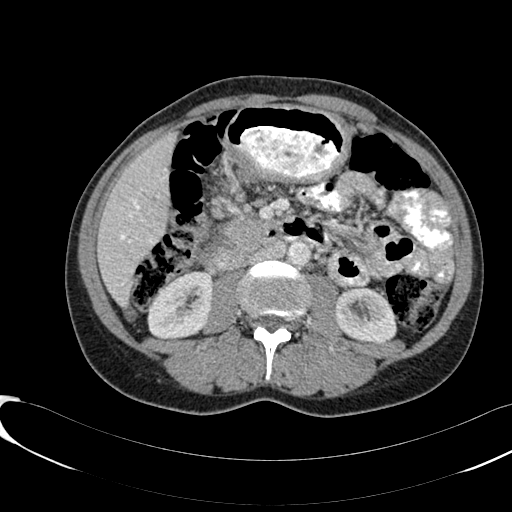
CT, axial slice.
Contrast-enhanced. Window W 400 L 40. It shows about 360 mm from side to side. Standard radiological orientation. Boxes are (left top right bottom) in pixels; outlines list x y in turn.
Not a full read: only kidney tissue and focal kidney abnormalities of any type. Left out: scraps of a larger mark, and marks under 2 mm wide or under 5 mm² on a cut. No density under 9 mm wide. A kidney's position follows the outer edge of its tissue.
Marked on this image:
The right renal parenchyma is at (146 270 214 340). The left renal parenchyma is at (334 287 399 345); the slice crosses its lower pole.
No lesion is recorded in the right kidney on this cut.